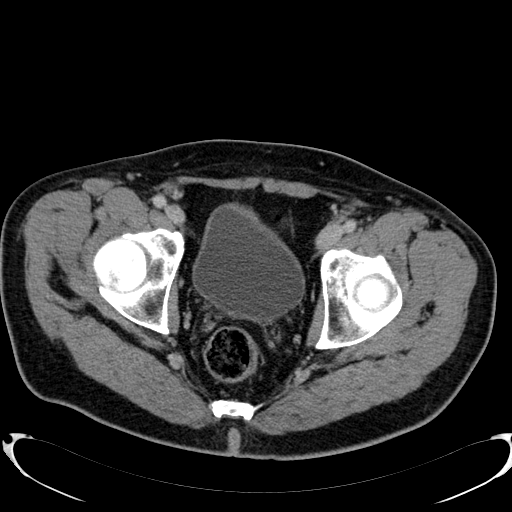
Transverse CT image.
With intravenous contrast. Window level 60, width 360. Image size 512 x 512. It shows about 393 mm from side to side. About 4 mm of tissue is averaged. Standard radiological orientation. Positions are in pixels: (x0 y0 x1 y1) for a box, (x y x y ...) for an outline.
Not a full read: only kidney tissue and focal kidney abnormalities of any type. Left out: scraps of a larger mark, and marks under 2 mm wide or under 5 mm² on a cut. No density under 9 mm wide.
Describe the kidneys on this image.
The slice lies below the level of the kidneys, by roughly 15 cm; no kidney tissue is cut.